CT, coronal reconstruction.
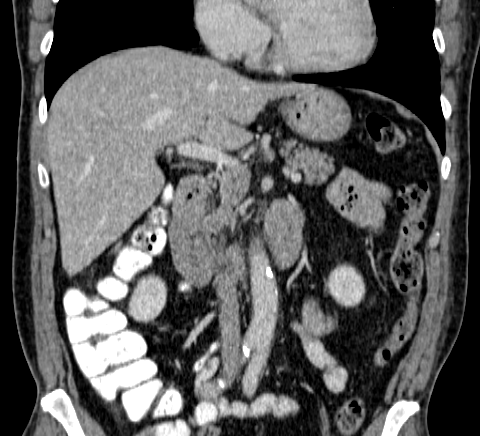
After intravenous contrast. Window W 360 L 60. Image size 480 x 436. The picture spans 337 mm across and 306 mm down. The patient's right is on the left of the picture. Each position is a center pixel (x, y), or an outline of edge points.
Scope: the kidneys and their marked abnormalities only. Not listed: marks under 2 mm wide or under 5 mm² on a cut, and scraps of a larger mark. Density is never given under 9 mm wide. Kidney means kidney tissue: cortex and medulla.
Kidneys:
Right kidney tissue: outline (144, 276) (157, 276) (160, 280) (163, 281) (166, 287) (165, 305) (158, 316) (150, 323) (139, 323) (132, 317) (129, 312) (129, 302) (131, 300) (133, 292) (138, 282). Left kidney tissue: outline (344, 263) (355, 268) (362, 276) (364, 282) (363, 297) (355, 306) (341, 306) (330, 295) (329, 290) (327, 288) (327, 281) (329, 279) (330, 272) (338, 265) (342, 265).
No focal abnormality is recorded in either kidney on this cut.